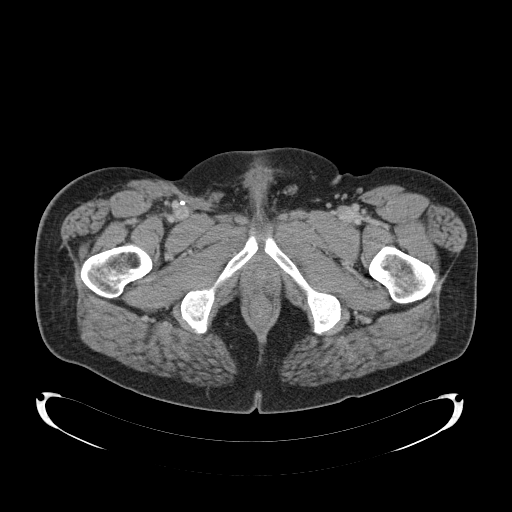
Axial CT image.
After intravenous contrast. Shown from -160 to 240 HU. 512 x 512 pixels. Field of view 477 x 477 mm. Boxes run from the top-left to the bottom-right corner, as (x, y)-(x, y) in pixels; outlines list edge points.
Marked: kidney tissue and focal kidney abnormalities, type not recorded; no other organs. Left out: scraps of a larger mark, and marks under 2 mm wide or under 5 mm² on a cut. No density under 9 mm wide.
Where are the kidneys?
This slice is roughly 24 cm below the level of the kidneys and shows no kidney.
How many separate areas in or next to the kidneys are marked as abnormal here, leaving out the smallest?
None.